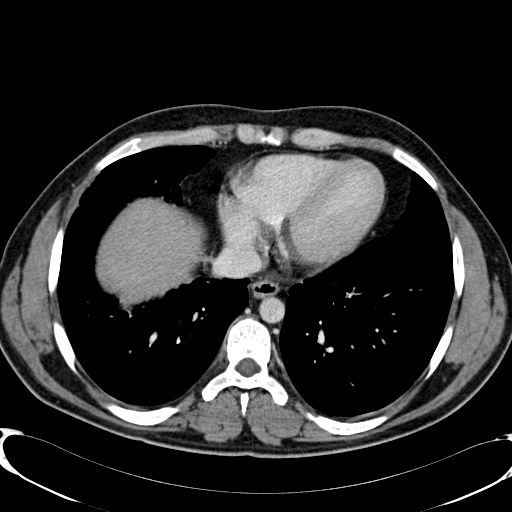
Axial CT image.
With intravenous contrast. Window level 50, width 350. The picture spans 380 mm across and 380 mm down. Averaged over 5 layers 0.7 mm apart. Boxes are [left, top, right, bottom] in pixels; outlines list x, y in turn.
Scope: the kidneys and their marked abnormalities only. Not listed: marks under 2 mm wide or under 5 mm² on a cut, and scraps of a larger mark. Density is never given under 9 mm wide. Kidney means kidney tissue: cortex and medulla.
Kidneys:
No kidney is on this slice, which lies about 7 cm above the level of the kidneys.